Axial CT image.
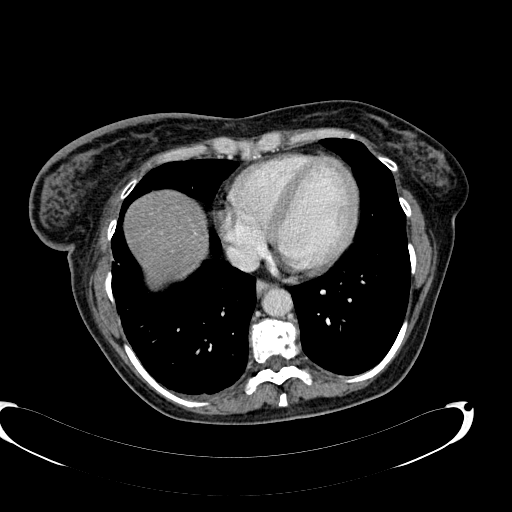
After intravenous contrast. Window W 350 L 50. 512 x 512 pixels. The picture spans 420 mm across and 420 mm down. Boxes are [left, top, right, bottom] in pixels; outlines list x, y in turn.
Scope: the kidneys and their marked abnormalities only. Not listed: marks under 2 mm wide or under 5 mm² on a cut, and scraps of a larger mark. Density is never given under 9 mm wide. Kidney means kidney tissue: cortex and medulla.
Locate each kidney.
No kidney is on this slice, which lies about 7 cm above the level of the kidneys.
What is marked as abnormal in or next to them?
None.